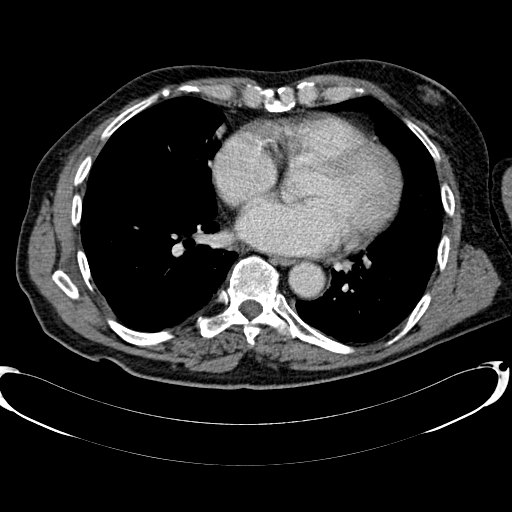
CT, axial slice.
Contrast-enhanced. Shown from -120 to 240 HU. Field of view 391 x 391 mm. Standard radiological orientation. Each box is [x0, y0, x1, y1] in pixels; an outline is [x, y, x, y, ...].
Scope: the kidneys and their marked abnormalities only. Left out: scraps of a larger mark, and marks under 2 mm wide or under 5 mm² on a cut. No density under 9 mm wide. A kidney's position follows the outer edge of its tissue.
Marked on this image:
The slice lies above the level of the kidneys, by about 11 cm; no kidney tissue is cut.